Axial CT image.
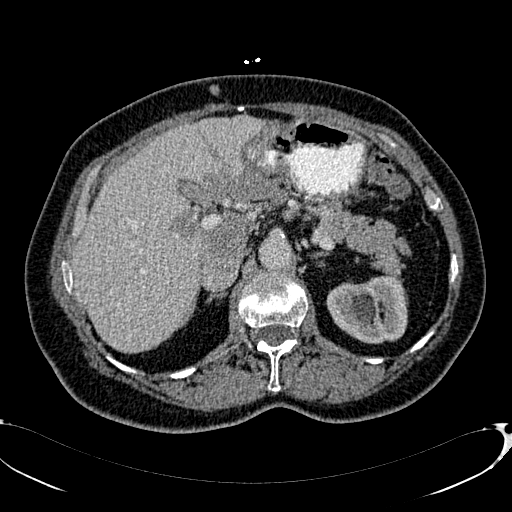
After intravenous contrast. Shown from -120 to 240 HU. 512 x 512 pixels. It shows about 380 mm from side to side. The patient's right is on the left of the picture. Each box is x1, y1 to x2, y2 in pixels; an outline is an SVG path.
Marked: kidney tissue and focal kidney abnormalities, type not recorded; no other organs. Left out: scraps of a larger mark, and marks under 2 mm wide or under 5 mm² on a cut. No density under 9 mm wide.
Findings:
No right kidney on this image. Left kidney tissue: x1=325 y1=275 x2=409 y2=346, cut through its upper third.
No focal abnormality is recorded in the left kidney on this cut.